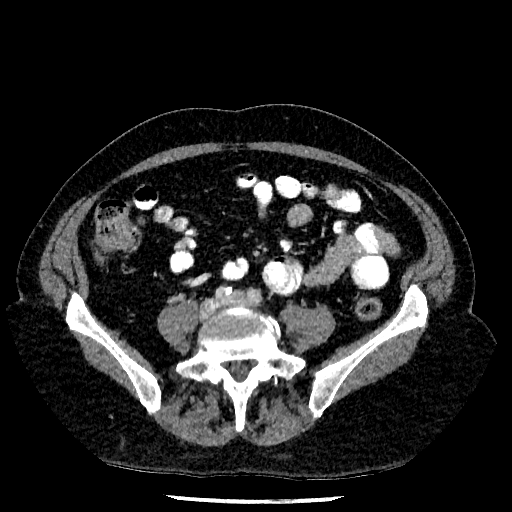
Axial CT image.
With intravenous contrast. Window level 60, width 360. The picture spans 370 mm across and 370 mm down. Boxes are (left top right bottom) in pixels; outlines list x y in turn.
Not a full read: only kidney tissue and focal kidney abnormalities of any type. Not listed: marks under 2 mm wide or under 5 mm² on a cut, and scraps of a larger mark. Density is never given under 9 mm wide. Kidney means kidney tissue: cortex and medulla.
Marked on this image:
No kidney is on this slice, which lies less than 3 cm below the level of the kidneys.